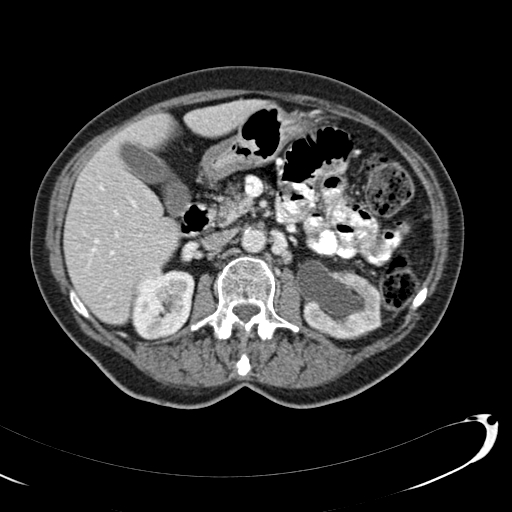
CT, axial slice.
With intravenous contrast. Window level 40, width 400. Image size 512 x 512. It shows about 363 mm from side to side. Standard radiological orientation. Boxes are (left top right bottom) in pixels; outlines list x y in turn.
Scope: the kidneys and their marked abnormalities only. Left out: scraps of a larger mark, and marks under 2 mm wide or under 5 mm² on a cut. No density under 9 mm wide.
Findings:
The right renal parenchyma is at (131 266 197 342), at the level of its upper pole. The left renal parenchyma is at (303 270 384 341); the slice crosses its mid portion.
No focal lesion is recorded in either kidney on this cut.